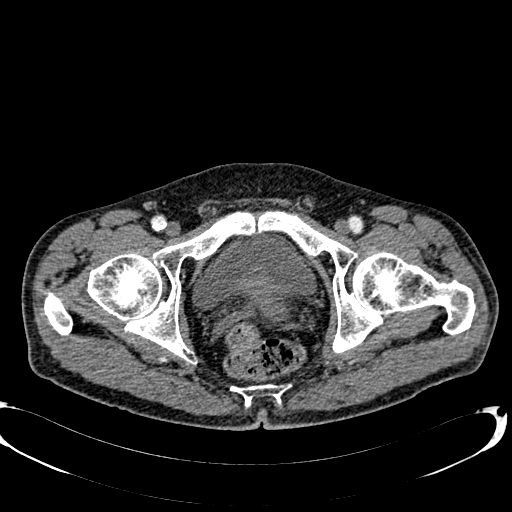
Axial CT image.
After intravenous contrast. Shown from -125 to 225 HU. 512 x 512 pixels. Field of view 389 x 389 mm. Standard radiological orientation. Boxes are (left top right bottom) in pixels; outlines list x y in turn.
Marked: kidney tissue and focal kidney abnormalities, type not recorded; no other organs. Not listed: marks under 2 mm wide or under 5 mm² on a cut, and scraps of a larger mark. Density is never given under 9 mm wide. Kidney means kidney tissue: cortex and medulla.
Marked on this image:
This slice is about 18 cm below the level of the kidney and shows no kidney.